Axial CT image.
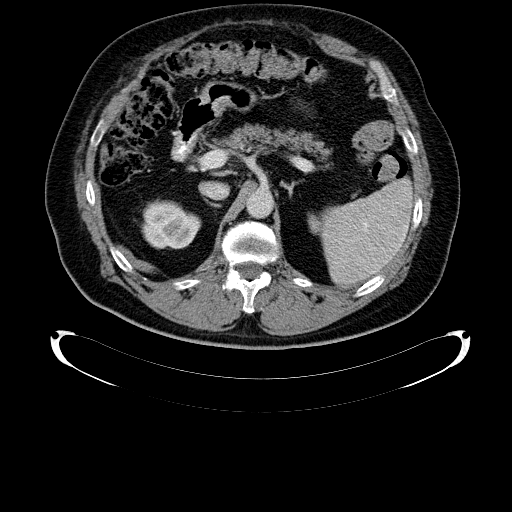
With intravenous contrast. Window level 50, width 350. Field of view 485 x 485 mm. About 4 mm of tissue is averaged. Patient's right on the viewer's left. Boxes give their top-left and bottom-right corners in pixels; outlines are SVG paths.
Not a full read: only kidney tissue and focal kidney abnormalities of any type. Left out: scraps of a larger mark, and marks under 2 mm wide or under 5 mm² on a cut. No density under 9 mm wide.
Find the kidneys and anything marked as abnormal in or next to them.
Right kidney x1=142 y1=201 x2=203 y2=251, cut through its upper pole. Left kidney tissue: x1=306 y1=213 x2=320 y2=235; the slice crosses its upper pole.
No focal abnormality is marked in the left kidney on this image.